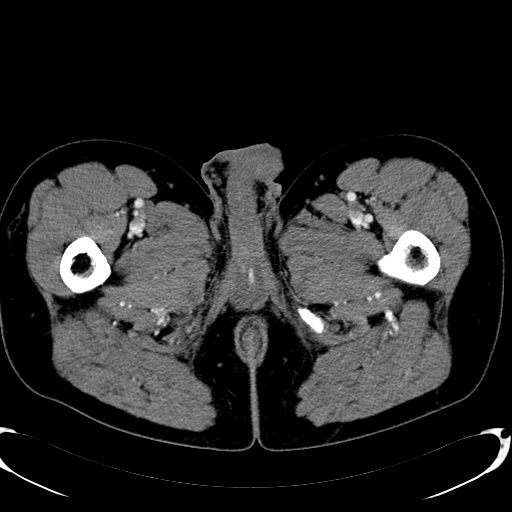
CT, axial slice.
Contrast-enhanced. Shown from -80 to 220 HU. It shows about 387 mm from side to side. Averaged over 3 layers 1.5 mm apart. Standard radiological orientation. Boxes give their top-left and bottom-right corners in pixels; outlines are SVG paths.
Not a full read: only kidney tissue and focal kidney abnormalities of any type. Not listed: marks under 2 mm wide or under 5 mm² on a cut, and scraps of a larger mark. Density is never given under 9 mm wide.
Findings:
No kidney is on this slice, which lies about 30 cm below the level of the kidney.